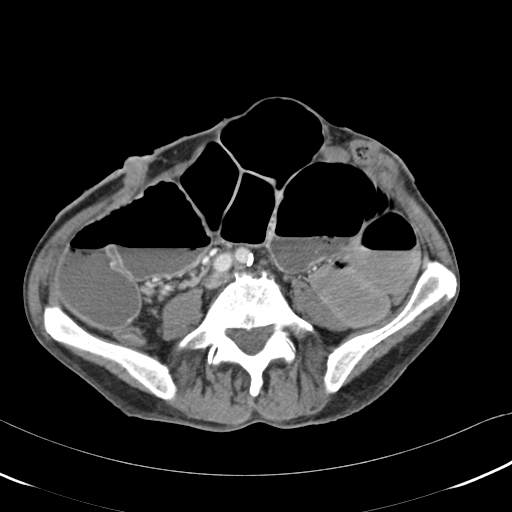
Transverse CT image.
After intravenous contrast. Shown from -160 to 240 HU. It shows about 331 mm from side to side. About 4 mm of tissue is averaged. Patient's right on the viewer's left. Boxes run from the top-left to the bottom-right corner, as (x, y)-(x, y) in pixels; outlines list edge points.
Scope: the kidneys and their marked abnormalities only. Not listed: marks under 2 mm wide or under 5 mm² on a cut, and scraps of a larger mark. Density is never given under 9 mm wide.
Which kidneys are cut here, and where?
This slice is roughly 7 cm below the level of the kidneys and shows no kidney.
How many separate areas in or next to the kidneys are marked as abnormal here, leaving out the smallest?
None.